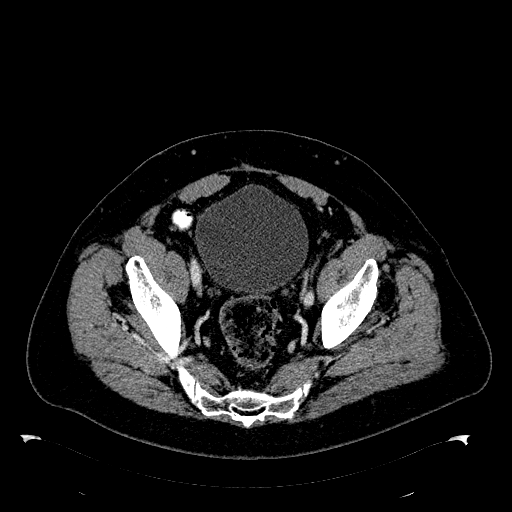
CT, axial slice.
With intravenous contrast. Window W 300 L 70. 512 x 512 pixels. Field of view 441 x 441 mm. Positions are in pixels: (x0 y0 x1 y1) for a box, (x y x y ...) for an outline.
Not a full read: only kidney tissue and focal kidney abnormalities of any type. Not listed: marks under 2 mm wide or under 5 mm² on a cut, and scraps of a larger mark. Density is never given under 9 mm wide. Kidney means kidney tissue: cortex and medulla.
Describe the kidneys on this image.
No kidney is on this slice, which lies about 14 cm below the level of the kidneys.